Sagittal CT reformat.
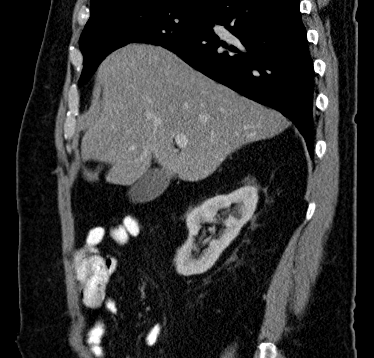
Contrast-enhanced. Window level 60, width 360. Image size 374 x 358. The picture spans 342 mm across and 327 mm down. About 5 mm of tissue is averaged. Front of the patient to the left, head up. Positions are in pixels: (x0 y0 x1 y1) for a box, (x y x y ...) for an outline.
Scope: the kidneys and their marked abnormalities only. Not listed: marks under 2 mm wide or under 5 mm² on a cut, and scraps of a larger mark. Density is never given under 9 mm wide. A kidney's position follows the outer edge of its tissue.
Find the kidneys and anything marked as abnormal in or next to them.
Right kidney (172 183 260 278).
The right kidney shows no marked focal abnormality here.